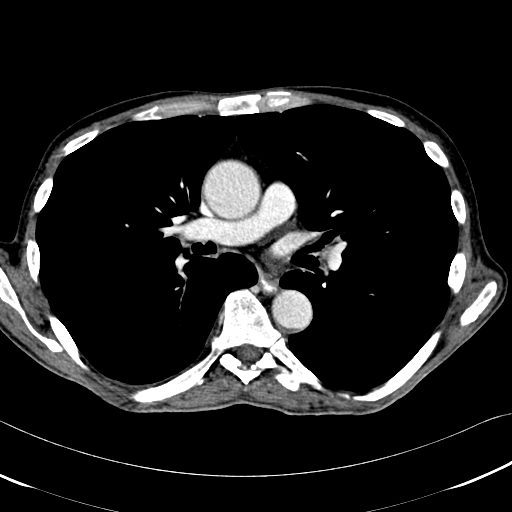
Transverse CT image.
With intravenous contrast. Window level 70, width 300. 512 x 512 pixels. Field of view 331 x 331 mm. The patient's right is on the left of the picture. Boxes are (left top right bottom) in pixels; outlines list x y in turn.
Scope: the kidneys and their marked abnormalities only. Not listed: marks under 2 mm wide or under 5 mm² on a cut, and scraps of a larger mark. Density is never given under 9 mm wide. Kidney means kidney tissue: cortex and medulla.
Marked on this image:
This slice is about 11 cm above the level of the kidneys and shows no kidney.